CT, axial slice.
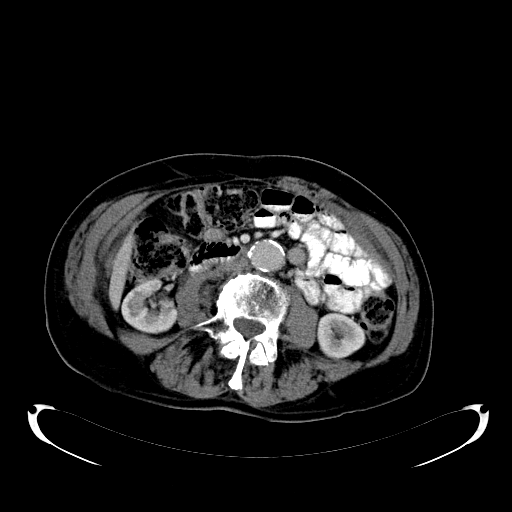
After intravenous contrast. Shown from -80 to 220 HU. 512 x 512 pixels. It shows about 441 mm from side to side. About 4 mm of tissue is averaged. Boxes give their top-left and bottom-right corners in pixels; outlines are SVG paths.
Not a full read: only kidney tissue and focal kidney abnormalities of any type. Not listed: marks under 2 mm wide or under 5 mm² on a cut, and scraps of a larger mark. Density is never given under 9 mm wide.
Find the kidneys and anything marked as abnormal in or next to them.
The right renal parenchyma is at x1=120 y1=275 x2=180 y2=335. Left kidney tissue: x1=315 y1=311 x2=368 y2=361, at the level of its lower pole.
Focal abnormality of the right kidney, at x1=132 y1=291 x2=142 y2=294; only its edge is cut here.
No focal abnormality is marked in the left kidney on this image.